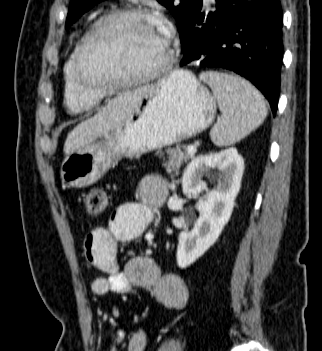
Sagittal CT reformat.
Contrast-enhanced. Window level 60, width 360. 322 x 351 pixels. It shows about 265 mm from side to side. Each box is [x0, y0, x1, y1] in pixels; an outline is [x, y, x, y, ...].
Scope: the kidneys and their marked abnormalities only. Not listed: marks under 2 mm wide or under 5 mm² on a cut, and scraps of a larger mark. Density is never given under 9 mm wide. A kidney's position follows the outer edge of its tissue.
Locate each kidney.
Left kidney [175, 145, 246, 270].
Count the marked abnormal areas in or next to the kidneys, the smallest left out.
None.
The left kidney shows no marked focal abnormality here.